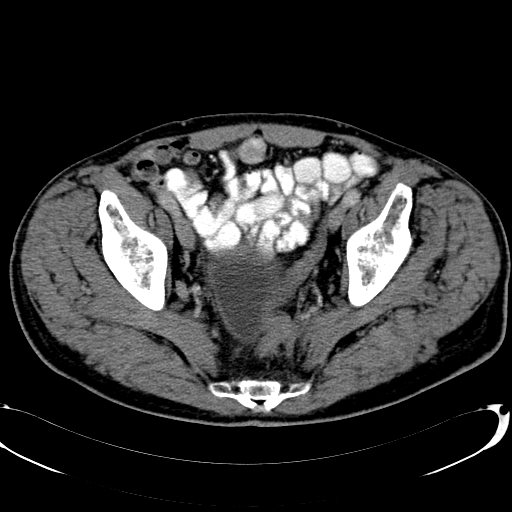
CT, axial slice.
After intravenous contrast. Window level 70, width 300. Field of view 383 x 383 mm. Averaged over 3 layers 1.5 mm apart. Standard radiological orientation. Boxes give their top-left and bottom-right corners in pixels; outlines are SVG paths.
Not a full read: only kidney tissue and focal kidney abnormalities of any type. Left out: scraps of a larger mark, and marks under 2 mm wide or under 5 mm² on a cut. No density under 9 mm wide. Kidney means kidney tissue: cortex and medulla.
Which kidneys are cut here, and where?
The slice lies below the level of the kidneys, by roughly 6 cm; no kidney tissue is cut.
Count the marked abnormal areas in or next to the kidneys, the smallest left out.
None.